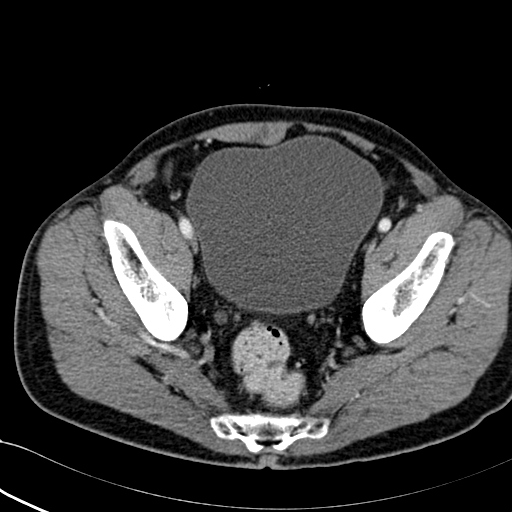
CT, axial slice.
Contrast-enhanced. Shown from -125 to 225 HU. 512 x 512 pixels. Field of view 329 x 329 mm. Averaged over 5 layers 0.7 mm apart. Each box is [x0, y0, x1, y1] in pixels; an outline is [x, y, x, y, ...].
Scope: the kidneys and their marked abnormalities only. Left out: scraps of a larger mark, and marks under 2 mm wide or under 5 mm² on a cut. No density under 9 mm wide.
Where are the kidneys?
This slice is roughly 13 cm below the level of the kidney and shows no kidney.
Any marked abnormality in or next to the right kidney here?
No.
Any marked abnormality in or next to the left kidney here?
No.